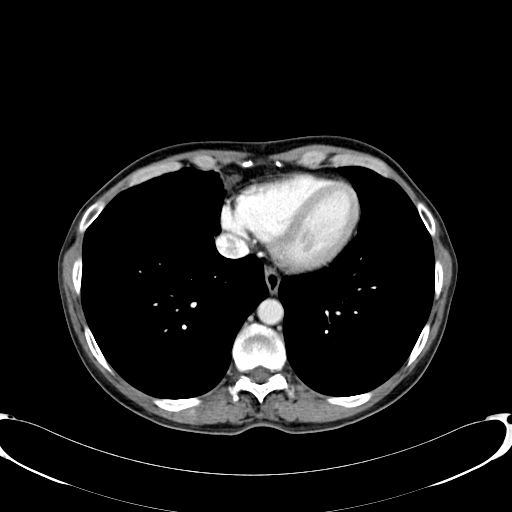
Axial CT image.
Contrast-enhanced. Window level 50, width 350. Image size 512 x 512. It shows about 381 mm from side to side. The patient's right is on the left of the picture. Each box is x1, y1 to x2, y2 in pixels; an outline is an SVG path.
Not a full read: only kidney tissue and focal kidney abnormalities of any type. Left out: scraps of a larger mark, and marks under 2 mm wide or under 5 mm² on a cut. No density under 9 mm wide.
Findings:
The slice lies above the level of the kidneys, by about 6 cm; no kidney tissue is cut.